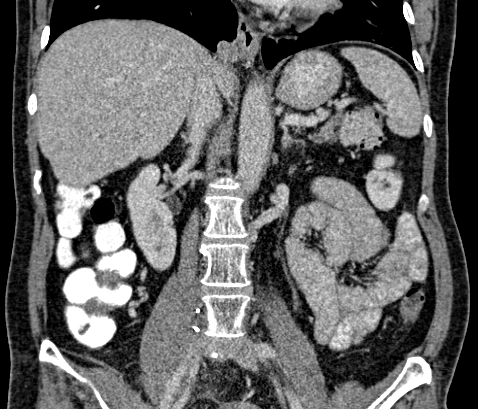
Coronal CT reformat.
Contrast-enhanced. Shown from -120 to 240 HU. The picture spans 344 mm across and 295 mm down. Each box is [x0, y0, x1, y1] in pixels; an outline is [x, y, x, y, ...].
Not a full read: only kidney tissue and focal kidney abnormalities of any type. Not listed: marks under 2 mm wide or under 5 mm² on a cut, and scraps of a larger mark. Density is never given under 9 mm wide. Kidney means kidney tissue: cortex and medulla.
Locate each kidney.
Right kidney [124, 162, 179, 272]. The left kidney is not seen on this cut.
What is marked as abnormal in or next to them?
- Right renal focal lesion, at [156, 245, 161, 253]; smaller than 5 mm in this plane.